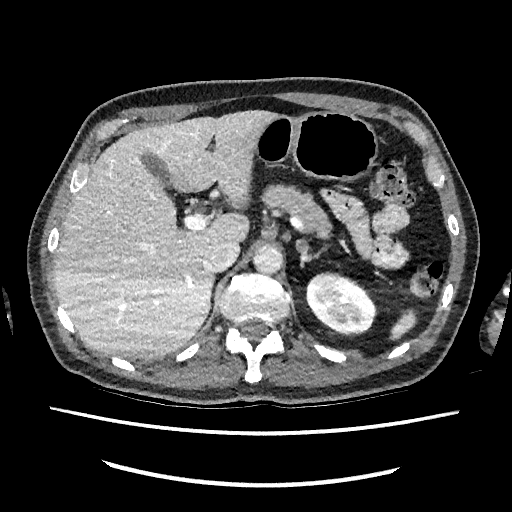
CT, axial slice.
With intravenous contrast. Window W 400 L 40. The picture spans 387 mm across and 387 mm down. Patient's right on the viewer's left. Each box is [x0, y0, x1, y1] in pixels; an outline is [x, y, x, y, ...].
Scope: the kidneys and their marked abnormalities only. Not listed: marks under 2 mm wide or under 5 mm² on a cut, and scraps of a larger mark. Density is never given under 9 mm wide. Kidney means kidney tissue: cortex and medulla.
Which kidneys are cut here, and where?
No right kidney on this image. Left kidney tissue: outline [321, 274, 335, 274, 339, 275, 342, 278, 348, 279, 350, 282, 360, 287, 368, 295, 368, 297, 372, 300, 374, 306, 373, 320, 368, 329, 366, 329, 363, 332, 343, 334, 342, 332, 337, 332, 334, 329, 328, 327, 316, 316, 310, 304, 308, 303, 307, 288, 311, 280], at the level of its upper third.
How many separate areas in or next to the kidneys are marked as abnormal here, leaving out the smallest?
None.
No lesion is recorded in the left kidney on this cut.